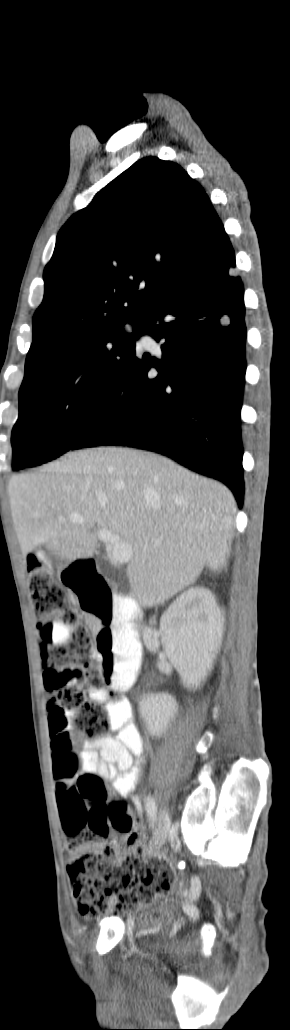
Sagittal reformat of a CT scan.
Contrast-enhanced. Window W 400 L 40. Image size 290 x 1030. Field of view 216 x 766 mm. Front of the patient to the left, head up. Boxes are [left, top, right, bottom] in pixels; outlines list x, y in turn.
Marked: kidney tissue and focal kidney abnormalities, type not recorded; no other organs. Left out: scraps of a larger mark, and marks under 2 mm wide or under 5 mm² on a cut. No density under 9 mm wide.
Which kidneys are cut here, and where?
Right kidney tissue: in two parts, outline [162, 693, 171, 695, 172, 698, 175, 700, 175, 713, 166, 730, 160, 736, 154, 737, 150, 735, 145, 727, 143, 718, 140, 714, 140, 705, 144, 696] and outline [195, 587, 205, 587, 214, 595, 218, 607, 224, 611, 224, 626, 222, 629, 222, 640, 220, 647, 217, 652, 215, 663, 210, 673, 196, 687, 187, 689, 182, 682, 182, 677, 170, 663, 166, 655, 159, 634, 159, 629, 161, 618, 175, 599, 185, 591].
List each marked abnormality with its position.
The right kidney shows no marked focal lesion here.